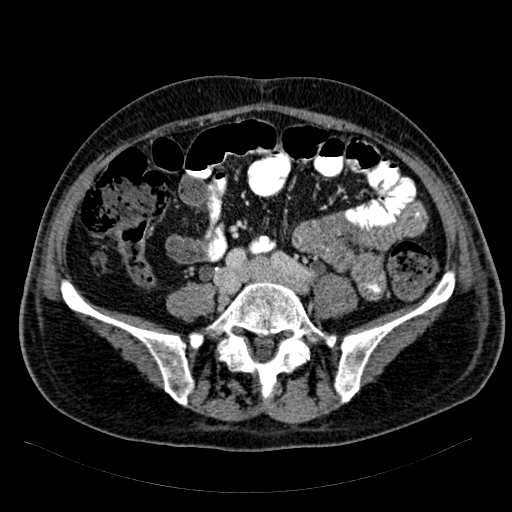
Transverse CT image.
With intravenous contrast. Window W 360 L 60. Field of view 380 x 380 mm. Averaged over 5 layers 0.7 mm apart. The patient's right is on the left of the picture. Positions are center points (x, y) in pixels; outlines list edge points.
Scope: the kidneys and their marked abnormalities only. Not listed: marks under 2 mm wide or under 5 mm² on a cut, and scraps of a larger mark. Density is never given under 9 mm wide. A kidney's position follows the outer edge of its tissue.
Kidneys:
This slice is roughly 3 cm below the level of the kidneys and shows no kidney.